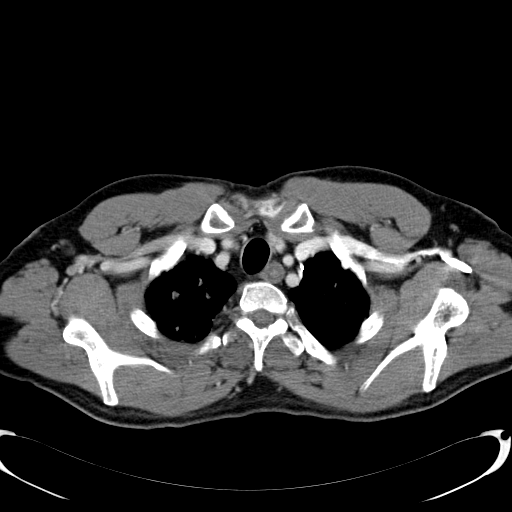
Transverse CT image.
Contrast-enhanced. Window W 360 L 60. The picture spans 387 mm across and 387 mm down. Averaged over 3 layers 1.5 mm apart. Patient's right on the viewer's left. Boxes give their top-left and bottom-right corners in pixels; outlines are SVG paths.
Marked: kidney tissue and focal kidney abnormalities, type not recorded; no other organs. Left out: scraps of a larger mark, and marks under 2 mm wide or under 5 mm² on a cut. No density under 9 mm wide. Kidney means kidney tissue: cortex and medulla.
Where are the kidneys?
The slice lies above the level of the kidney, by about 22 cm; no kidney tissue is cut.
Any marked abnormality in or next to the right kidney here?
No.
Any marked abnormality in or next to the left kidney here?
No.